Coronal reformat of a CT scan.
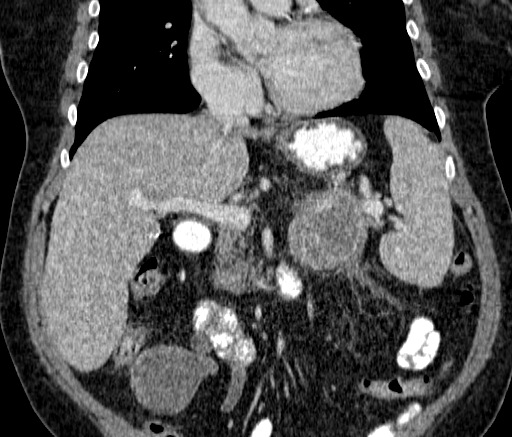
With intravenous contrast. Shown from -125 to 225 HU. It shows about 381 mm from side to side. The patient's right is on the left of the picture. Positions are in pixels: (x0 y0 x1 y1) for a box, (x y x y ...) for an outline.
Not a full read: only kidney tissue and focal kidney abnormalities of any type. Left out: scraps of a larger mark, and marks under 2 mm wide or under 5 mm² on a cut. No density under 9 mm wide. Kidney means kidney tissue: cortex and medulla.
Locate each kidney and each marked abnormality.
The right kidney is not seen on this cut. No left kidney tissue is outlined on this cut, only the mass.
61 x 55 mm mass next to the left kidney, outline (323 191 340 191 348 194 364 226 362 244 361 247 358 249 356 256 351 260 344 262 341 266 333 270 315 270 307 266 305 262 298 258 292 252 290 244 289 226 296 214 304 208 306 204 316 198 315 194); more likely arising from the adrenal gland than from the kidney; attenuation near 60 HU.